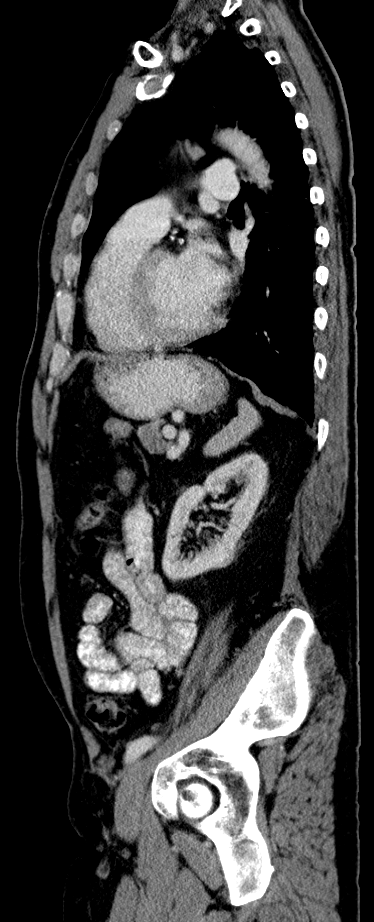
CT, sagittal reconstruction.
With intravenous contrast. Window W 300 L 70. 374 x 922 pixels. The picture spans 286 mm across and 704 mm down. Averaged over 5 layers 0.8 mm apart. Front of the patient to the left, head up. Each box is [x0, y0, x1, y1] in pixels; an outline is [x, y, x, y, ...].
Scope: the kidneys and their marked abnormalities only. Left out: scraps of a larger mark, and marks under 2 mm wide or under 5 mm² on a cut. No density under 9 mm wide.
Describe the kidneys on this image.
Left kidney tissue: outline [246, 452, 257, 453, 267, 463, 268, 479, 264, 494, 260, 500, 259, 505, 252, 517, 250, 524, 242, 535, 241, 547, 238, 548, 236, 545, 232, 543, 219, 539, 226, 530, 230, 521, 234, 504, 238, 499, 243, 488, 243, 486, 239, 484, 235, 479, 234, 479, 230, 482, 223, 493, 207, 494, 203, 500, 192, 510, 187, 523, 187, 527, 182, 537, 181, 552, 183, 555, 185, 557, 192, 557, 200, 552, 204, 552, 207, 555, 207, 562, 211, 567, 195, 577, 183, 580, 171, 580, 163, 570, 162, 561, 166, 546, 167, 529, 170, 523, 172, 511, 177, 500, 186, 489, 193, 485, 202, 485, 212, 471].
[{"finding": "lesion", "kidney": "left", "site": "posterior part", "size": "2.7 x 2.3 cm", "density": "mean about 120 HU, similar to the adjacent parenchyma (120 HU)", "location": "[203, 538, 239, 570]"}]